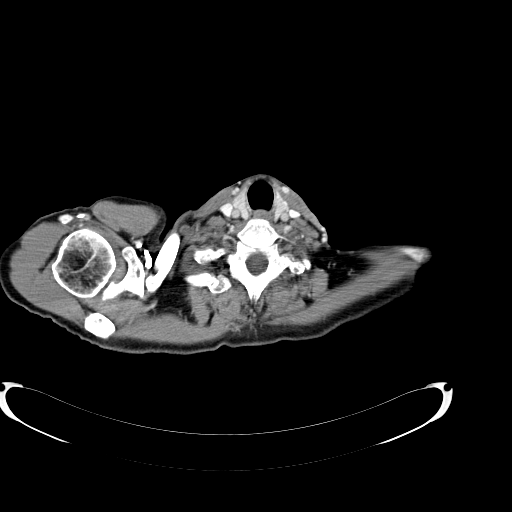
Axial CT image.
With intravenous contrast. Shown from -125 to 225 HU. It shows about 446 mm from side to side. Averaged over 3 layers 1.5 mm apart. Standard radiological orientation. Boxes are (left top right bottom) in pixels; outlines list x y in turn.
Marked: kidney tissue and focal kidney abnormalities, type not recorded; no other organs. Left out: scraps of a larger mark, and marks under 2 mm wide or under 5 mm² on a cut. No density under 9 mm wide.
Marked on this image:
The slice lies above the level of the kidneys, by roughly 30 cm; no kidney tissue is cut.